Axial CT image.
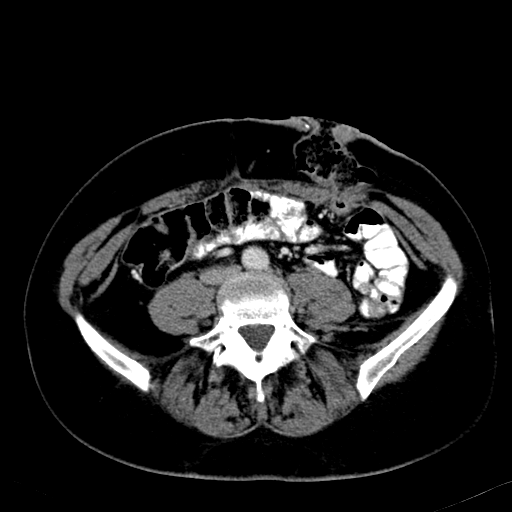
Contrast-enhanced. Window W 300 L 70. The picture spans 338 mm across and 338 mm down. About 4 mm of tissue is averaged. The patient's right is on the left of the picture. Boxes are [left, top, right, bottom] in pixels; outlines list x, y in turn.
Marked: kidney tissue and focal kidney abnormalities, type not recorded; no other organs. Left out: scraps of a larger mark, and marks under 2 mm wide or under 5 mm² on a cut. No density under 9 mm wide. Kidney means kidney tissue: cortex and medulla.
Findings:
No kidney is on this slice, which lies about 3 cm below the level of the kidneys.